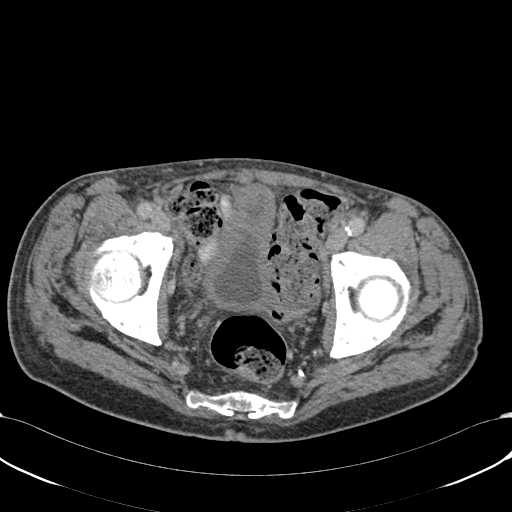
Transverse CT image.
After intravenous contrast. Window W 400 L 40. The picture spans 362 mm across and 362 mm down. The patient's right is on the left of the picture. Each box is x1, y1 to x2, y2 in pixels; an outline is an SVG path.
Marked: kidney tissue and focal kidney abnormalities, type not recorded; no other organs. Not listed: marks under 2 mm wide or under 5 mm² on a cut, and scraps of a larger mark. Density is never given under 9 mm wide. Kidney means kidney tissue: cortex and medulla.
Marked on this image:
The slice lies below the level of the kidneys, by roughly 14 cm; no kidney tissue is cut.